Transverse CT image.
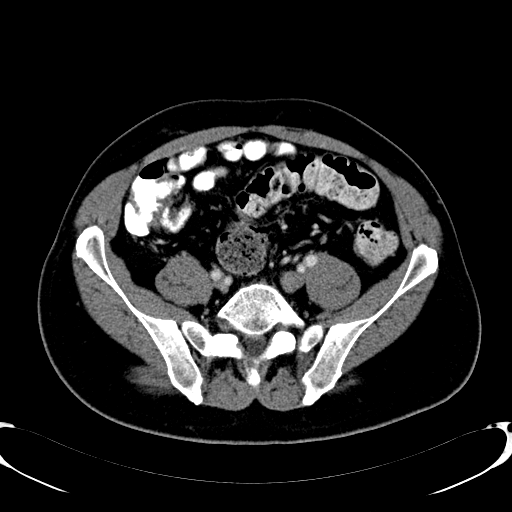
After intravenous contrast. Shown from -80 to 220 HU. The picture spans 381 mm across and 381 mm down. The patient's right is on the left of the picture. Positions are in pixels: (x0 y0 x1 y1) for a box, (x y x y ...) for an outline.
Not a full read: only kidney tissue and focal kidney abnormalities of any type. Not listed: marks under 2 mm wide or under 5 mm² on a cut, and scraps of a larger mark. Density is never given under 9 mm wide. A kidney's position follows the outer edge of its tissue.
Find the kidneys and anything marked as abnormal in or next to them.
No kidney is on this slice, which lies roughly 9 cm below the level of the kidneys.